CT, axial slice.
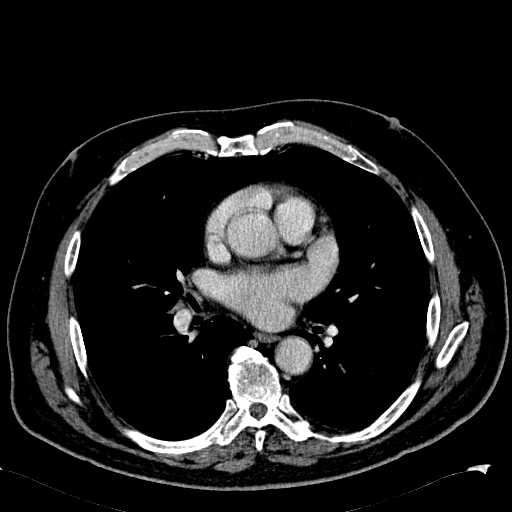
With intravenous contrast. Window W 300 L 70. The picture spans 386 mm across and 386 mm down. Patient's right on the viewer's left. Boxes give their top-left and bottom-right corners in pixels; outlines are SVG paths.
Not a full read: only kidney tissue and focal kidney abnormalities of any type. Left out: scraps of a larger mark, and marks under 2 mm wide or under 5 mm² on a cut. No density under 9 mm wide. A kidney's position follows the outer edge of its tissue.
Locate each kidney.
No kidney is on this slice, which lies roughly 16 cm above the level of the kidney.
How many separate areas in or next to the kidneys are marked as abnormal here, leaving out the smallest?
None.